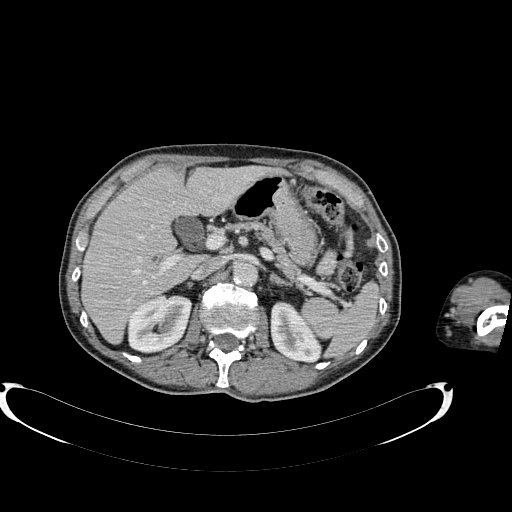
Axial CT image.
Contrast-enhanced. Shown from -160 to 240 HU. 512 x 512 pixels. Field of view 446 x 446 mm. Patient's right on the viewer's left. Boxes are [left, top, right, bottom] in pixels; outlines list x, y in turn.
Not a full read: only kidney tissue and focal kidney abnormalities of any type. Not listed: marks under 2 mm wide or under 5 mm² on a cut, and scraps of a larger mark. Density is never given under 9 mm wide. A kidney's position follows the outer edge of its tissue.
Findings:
Right kidney [126, 293, 194, 354]. Left kidney [269, 300, 323, 365]; the slice crosses its upper third.
No lesion is recorded in either kidney on this cut.